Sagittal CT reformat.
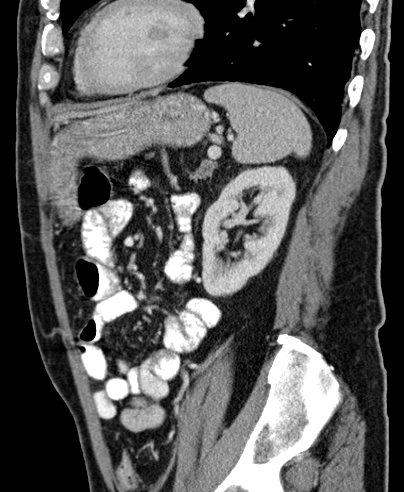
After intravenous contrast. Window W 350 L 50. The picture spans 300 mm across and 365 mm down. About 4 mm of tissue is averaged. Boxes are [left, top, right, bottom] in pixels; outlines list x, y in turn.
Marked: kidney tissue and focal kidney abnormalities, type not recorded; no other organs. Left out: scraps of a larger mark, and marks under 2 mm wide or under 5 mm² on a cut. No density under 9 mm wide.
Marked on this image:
Left kidney [200, 164, 298, 297].
No focal abnormality is marked in the left kidney on this image.